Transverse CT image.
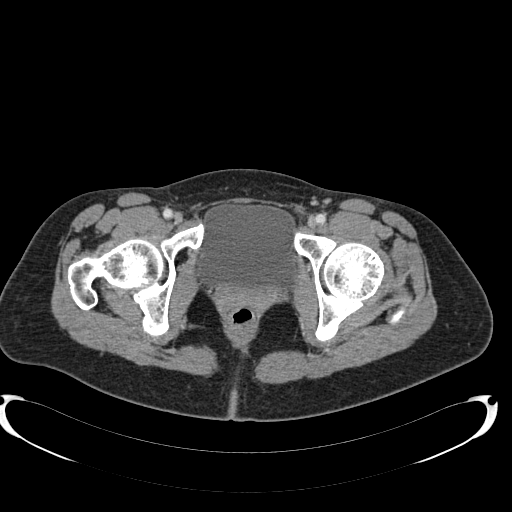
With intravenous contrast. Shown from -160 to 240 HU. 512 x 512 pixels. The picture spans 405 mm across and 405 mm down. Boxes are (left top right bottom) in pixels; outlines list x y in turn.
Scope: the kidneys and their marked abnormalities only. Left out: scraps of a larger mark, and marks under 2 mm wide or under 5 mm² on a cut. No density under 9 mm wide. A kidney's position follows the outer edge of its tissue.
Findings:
This slice is roughly 18 cm below the level of the kidney and shows no kidney.